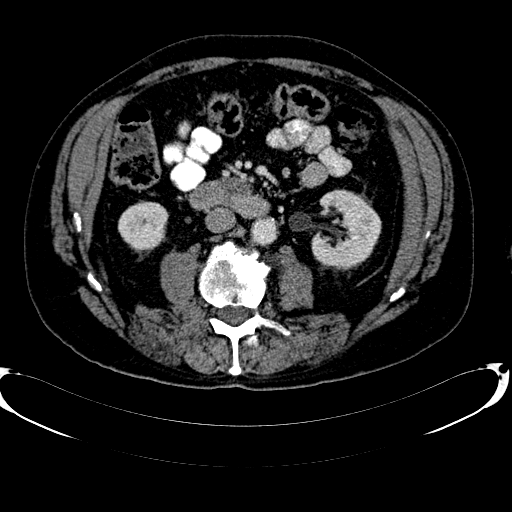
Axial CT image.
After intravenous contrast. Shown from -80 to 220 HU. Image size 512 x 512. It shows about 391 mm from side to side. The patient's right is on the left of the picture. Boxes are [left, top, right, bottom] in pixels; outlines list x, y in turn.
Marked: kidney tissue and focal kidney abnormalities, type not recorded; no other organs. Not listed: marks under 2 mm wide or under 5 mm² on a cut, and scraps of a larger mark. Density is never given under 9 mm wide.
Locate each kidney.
Right kidney tissue: [117, 200, 171, 252], at the level of its lower pole. Left kidney tissue: [310, 188, 383, 270]; the slice crosses its mid portion.
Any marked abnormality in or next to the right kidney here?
No. No focal lesion is recorded in the right kidney on this cut.
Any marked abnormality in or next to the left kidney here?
None to list on this cut.